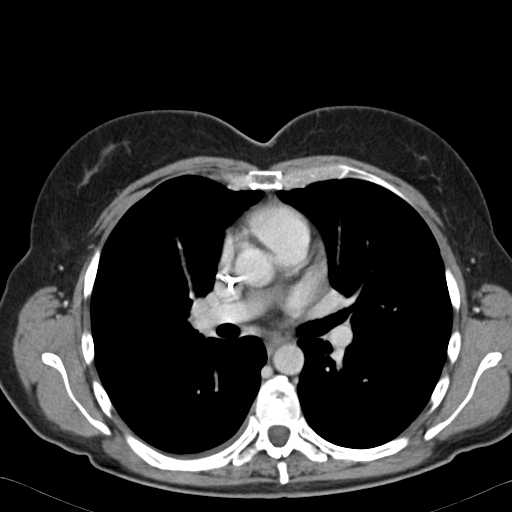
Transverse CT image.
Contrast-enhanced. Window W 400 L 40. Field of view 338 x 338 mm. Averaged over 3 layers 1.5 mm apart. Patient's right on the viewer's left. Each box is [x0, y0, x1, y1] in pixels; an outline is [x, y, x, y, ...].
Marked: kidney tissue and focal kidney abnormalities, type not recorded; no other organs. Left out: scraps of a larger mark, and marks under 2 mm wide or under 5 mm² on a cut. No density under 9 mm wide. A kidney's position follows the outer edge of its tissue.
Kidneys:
No kidney is on this slice, which lies about 12 cm above the level of the kidneys.